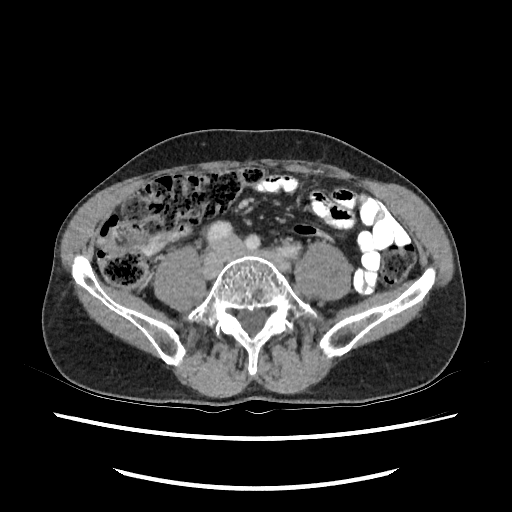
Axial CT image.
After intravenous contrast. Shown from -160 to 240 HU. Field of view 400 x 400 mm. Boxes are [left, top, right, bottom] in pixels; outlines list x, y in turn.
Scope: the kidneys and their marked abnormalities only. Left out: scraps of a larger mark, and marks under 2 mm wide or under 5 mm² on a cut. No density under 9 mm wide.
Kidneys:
This slice is roughly 5 cm below the level of the kidneys and shows no kidney.